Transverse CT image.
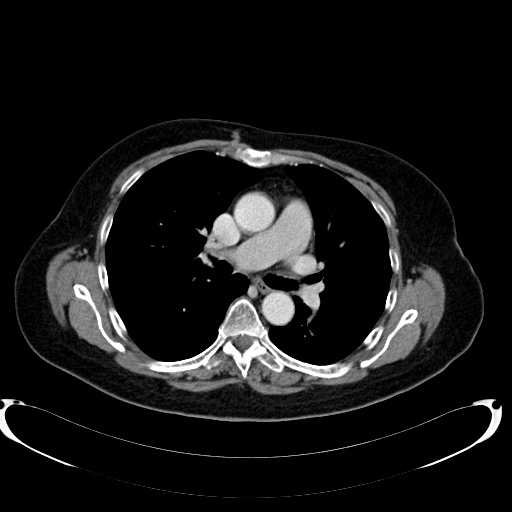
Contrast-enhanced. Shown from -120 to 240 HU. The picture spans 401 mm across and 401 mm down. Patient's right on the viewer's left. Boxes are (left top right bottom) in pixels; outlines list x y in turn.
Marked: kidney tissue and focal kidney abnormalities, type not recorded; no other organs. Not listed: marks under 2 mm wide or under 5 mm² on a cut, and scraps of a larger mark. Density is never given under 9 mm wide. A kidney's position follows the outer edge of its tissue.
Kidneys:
No kidney is on this slice, which lies about 14 cm above the level of the kidneys.